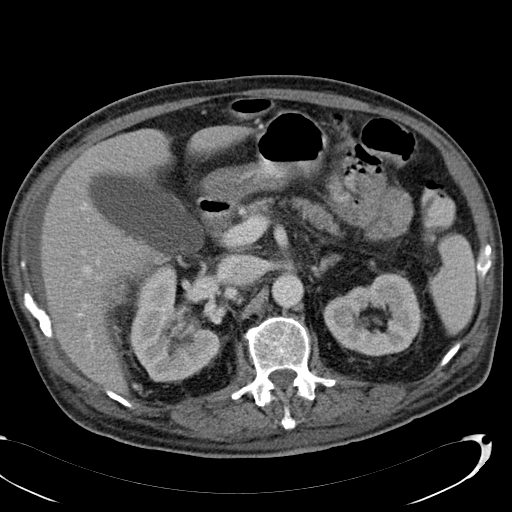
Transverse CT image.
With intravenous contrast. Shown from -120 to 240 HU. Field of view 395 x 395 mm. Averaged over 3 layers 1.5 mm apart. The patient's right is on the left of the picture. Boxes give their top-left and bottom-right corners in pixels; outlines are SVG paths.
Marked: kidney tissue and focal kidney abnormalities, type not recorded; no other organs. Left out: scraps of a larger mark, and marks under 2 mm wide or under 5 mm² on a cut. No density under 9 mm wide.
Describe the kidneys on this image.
Right kidney x1=129 y1=266 x2=221 y2=383. The left renal parenchyma is at x1=322 y1=271 x2=423 y2=358.
- Focal abnormality of the right kidney, anterolateral part, 24 by 16 mm, at x1=104 y1=278 x2=128 y2=310; separate from the kidney tissue on this cut, joined to it elsewhere; mean about 55 HU.
The left kidney shows no marked focal abnormality here.